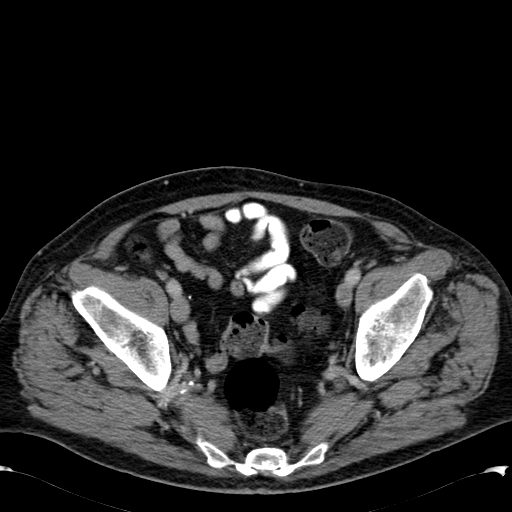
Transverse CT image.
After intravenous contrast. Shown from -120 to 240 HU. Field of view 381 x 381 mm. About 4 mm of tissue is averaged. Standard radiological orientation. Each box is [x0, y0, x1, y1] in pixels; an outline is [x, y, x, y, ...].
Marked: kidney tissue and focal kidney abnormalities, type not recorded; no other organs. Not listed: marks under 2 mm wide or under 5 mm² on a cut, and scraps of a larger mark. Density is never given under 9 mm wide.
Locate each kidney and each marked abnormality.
This slice is roughly 13 cm below the level of the kidneys and shows no kidney.